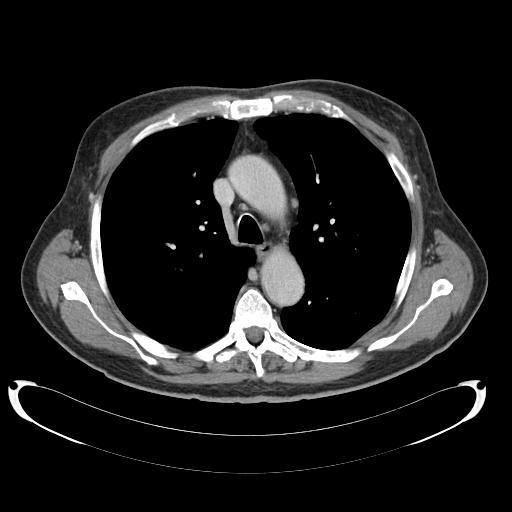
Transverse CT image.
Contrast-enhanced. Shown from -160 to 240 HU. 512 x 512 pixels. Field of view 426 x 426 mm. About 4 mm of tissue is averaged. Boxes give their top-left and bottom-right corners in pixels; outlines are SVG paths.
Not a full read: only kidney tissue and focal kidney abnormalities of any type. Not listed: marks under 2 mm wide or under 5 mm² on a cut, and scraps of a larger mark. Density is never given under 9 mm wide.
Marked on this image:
The slice lies above the level of the kidneys, by roughly 18 cm; no kidney tissue is cut.